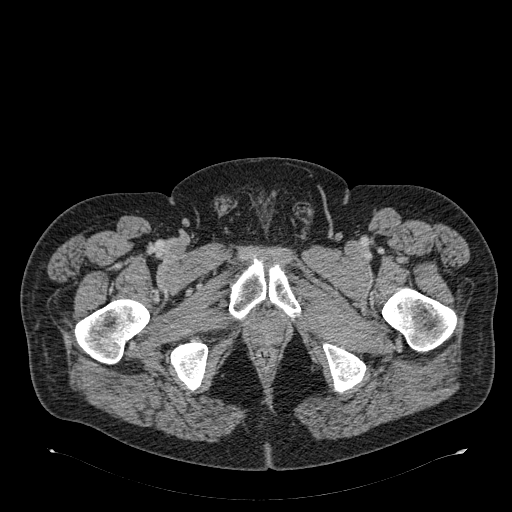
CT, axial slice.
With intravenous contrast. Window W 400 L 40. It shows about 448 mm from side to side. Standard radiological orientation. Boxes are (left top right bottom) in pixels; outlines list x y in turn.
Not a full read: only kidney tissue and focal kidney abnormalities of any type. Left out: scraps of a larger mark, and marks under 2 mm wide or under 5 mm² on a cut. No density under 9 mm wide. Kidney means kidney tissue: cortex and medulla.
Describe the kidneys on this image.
No kidney is on this slice, which lies about 25 cm below the level of the kidneys.